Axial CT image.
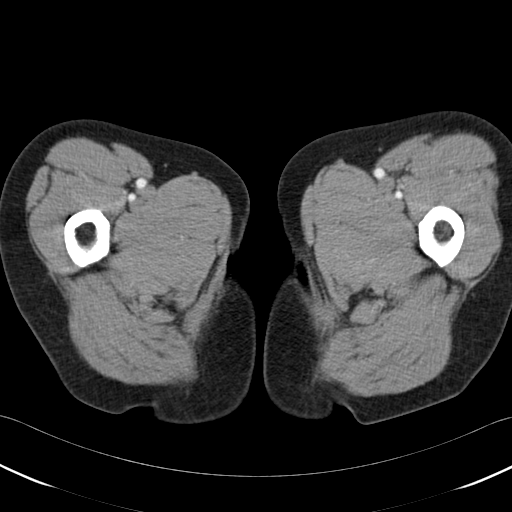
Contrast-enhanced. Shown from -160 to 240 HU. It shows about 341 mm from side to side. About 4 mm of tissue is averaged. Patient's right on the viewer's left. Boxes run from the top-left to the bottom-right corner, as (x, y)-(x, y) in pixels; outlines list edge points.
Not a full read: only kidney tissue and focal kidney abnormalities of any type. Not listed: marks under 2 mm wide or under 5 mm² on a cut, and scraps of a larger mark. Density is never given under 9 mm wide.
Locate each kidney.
This slice is about 26 cm below the level of the kidneys and shows no kidney.
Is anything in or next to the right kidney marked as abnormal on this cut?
No.
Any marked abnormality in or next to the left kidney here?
No.